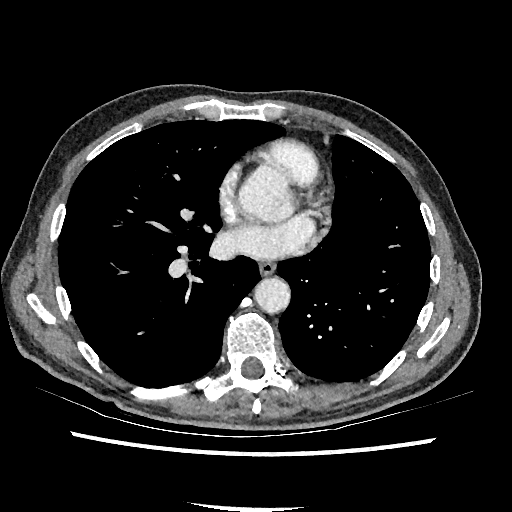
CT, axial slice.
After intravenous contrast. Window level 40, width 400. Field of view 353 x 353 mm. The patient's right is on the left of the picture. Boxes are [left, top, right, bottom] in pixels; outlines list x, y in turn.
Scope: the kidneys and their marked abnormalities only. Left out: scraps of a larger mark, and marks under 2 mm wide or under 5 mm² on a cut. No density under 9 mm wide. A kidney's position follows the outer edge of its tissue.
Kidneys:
This slice is roughly 9 cm above the level of the kidneys and shows no kidney.